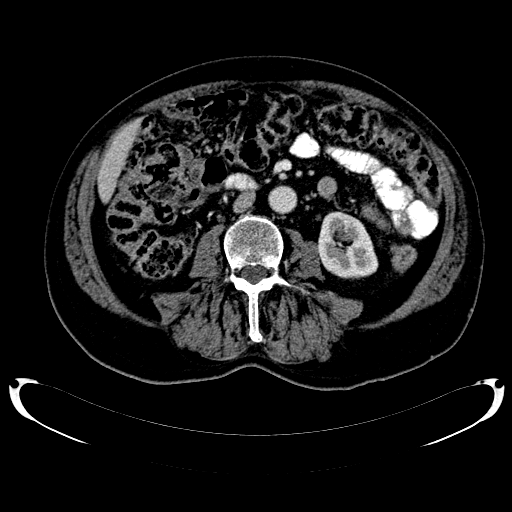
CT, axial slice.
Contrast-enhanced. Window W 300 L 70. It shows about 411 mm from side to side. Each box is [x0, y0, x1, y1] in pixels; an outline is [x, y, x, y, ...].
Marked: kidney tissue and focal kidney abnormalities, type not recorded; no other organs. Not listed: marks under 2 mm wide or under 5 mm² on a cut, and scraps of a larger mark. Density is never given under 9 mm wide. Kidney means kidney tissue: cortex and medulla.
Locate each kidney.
The right kidney is not seen on this cut. Left kidney tissue: [316, 210, 380, 281].
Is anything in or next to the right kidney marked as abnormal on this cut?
No.
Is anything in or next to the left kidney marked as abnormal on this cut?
No. No focal lesion is recorded in the left kidney on this cut.